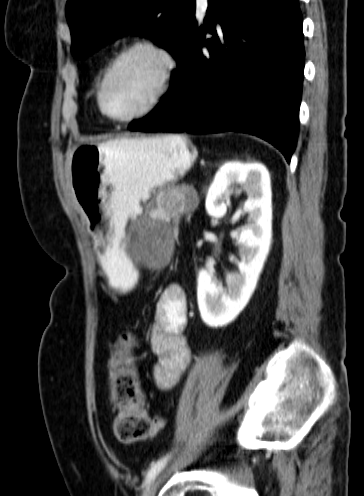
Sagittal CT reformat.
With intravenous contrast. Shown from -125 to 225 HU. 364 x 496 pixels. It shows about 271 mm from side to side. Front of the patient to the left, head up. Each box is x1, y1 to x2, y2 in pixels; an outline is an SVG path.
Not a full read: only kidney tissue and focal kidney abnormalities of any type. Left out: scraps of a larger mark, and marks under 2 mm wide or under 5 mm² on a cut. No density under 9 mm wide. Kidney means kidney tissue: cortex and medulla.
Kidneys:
Left kidney x1=196 y1=159 x2=274 y2=329.
No focal abnormality is marked in the left kidney on this image.